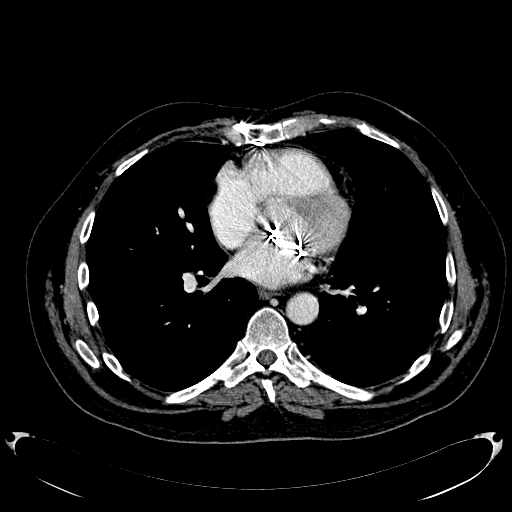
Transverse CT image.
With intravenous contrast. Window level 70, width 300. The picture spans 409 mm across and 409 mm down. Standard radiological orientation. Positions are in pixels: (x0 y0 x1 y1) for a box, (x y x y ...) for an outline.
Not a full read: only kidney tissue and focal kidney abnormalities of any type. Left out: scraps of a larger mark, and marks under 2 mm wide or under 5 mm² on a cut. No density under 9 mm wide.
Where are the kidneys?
No kidney is on this slice, which lies about 9 cm above the level of the kidneys.
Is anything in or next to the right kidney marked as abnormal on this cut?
No.
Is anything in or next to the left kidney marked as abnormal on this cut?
No.